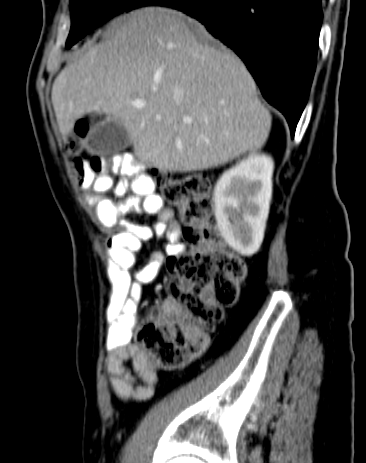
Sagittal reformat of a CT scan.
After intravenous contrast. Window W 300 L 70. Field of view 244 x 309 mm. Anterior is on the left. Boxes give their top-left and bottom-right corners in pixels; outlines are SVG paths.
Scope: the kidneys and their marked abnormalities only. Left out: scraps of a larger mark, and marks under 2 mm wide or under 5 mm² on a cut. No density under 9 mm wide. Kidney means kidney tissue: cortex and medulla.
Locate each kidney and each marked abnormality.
Right kidney tissue: outline M251 154L267 155L273 160V195L267 217V226L260 248L254 254L249 256H241L235 254L224 242L219 234L214 213L213 194L215 185L221 175L238 161Z.
No focal abnormality is marked in the right kidney on this image.